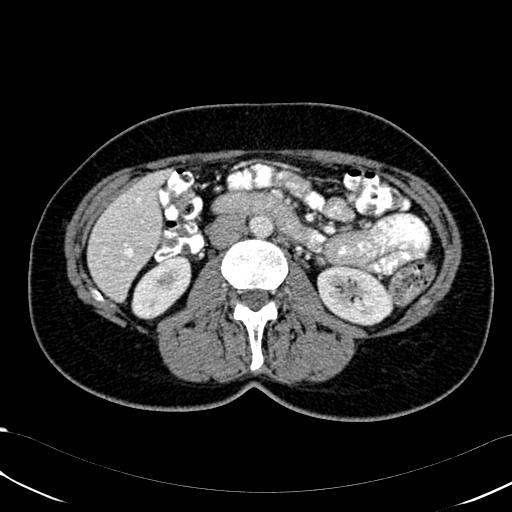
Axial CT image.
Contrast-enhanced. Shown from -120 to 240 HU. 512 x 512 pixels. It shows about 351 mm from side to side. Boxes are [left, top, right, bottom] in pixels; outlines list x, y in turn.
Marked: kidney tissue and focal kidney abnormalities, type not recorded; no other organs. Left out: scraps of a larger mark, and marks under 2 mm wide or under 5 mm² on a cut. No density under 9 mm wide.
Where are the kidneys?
The right renal parenchyma is at [131, 255, 193, 320], at the level of its lower pole. The left renal parenchyma is at [316, 265, 394, 327]; the slice crosses its lower pole.
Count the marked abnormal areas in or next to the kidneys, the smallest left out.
None.
No focal abnormality is marked in either kidney on this image.